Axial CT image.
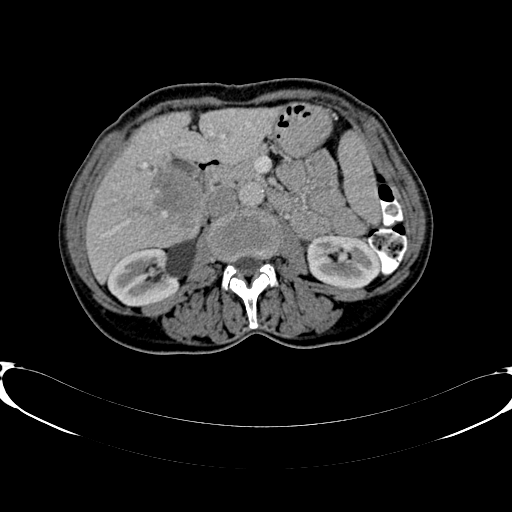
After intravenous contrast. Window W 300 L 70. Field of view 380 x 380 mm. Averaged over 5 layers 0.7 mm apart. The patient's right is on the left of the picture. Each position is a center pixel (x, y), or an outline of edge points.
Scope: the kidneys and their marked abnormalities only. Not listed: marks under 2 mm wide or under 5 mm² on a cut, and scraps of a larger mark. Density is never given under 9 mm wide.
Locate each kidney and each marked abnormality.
Right kidney tissue: outline (146, 249) (161, 249) (167, 253) (166, 268) (163, 270) (157, 270) (151, 266) (149, 268) (148, 271) (150, 279) (152, 281) (156, 281) (165, 274) (170, 275) (178, 281) (178, 291) (166, 300) (157, 301) (146, 306) (125, 305) (110, 291) (108, 287) (109, 277) (115, 270) (117, 264) (124, 257) (134, 252) (140, 252). Left kidney tissue: outline (323, 236) (349, 236) (353, 238) (358, 238) (360, 240) (364, 240) (375, 251) (380, 259) (381, 270) (379, 275) (368, 286) (362, 288) (341, 288) (331, 286) (315, 278) (310, 270) (308, 261) (308, 249) (310, 244) (316, 238).
No lesion is recorded in either kidney on this cut.